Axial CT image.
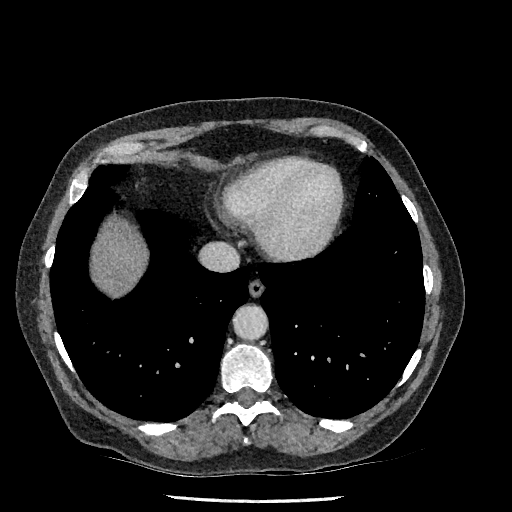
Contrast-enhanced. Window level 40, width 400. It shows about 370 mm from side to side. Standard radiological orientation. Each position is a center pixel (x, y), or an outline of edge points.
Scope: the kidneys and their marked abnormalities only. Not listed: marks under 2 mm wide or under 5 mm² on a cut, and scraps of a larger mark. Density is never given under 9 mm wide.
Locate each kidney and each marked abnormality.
The slice lies above the level of the kidneys, by about 6 cm; no kidney tissue is cut.